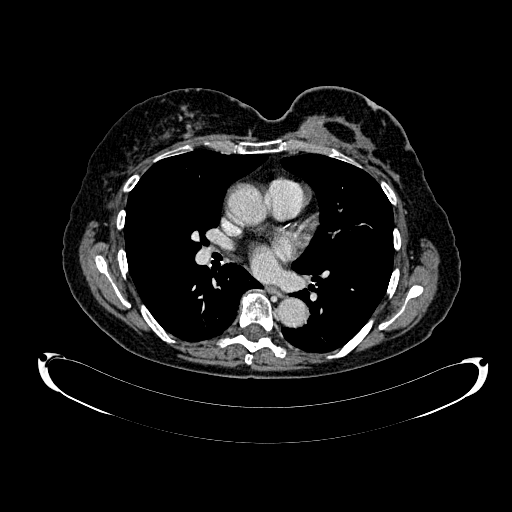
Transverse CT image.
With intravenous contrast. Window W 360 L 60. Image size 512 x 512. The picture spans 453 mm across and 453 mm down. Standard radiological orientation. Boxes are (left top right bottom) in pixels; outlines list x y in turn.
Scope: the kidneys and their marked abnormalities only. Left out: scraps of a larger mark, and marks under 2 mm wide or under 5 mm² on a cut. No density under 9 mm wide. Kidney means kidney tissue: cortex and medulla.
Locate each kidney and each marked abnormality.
The slice lies above the level of the kidneys, by about 14 cm; no kidney tissue is cut.